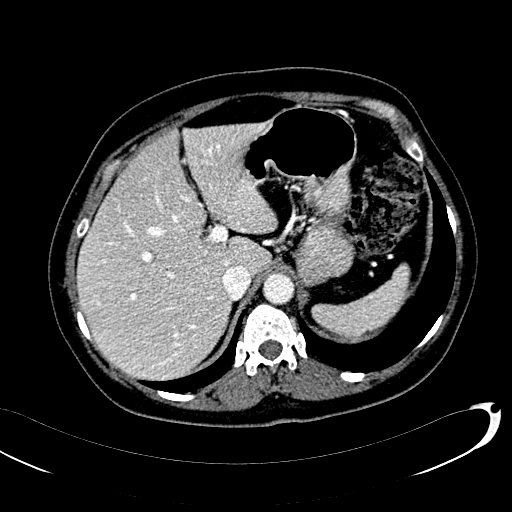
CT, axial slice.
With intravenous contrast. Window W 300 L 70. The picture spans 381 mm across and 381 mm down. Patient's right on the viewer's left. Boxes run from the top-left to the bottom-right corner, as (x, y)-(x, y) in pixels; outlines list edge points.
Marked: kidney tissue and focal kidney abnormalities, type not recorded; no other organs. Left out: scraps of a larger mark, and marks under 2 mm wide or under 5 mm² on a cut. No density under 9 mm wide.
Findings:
No kidney is on this slice, which lies roughly 3 cm above the level of the kidneys.